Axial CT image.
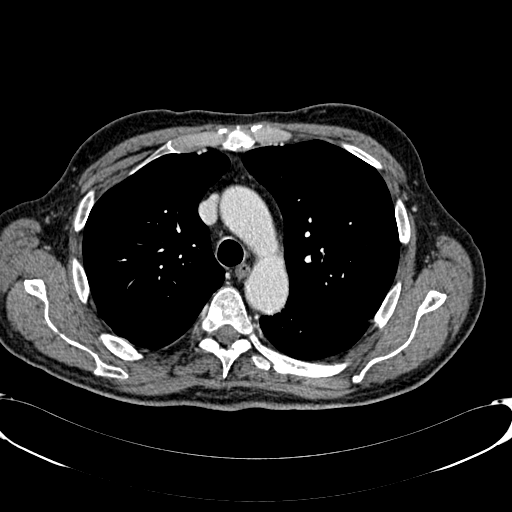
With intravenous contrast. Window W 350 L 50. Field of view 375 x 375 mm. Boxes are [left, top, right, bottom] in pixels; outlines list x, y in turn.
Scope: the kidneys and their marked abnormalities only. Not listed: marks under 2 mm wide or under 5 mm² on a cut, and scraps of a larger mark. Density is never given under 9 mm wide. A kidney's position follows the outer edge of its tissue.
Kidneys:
The slice lies above the level of the kidneys, by roughly 19 cm; no kidney tissue is cut.